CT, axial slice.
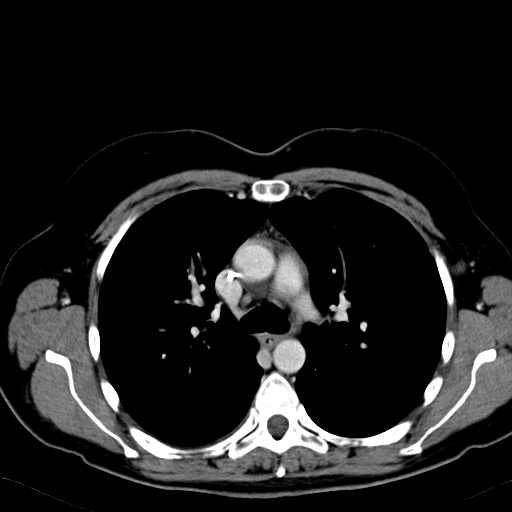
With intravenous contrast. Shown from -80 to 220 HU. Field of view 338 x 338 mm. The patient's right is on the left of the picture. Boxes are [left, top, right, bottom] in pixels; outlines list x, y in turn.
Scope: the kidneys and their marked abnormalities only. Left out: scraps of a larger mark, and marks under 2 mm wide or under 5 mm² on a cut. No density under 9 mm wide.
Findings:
This slice is roughly 15 cm above the level of the kidneys and shows no kidney.